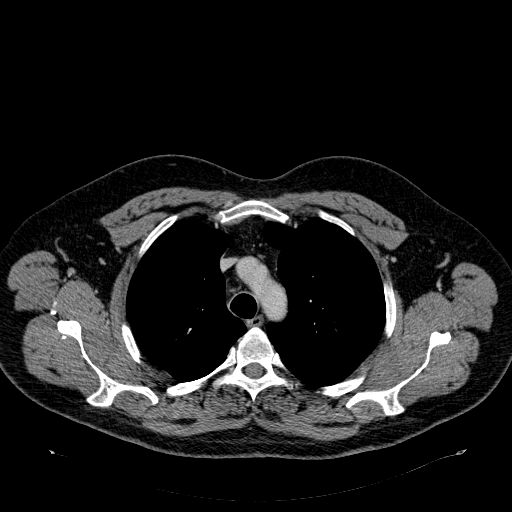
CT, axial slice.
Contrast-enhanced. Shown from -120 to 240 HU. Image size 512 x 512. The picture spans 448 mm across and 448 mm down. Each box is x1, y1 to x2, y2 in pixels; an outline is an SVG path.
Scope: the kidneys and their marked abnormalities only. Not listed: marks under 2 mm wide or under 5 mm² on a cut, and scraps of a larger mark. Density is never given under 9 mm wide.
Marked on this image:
No kidney is on this slice, which lies roughly 23 cm above the level of the kidneys.